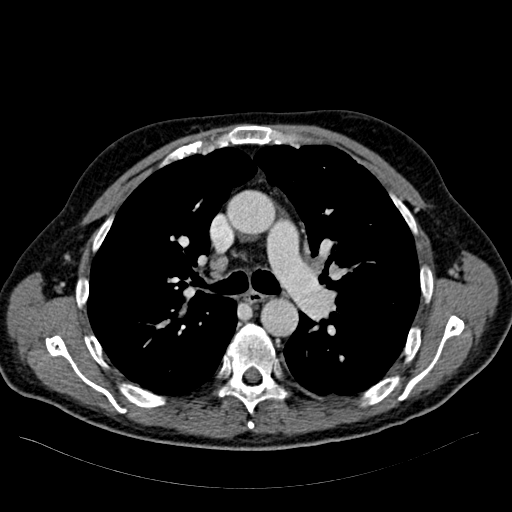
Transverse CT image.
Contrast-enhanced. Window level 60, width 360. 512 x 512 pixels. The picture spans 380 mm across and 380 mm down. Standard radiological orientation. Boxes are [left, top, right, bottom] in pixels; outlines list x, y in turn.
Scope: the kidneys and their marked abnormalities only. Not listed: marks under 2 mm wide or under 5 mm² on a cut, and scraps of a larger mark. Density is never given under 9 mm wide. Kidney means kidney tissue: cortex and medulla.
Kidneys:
The slice lies above the level of the kidneys, by about 17 cm; no kidney tissue is cut.